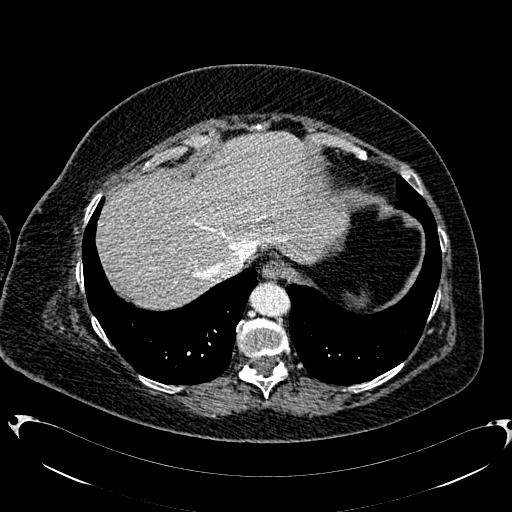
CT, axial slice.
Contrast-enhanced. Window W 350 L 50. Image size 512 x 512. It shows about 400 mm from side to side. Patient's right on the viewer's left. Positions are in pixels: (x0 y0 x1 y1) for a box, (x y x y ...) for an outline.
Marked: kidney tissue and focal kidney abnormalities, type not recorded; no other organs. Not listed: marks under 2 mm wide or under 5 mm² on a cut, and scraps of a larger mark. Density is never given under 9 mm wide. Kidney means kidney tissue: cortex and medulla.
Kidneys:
This slice is about 6 cm above the level of the kidneys and shows no kidney.